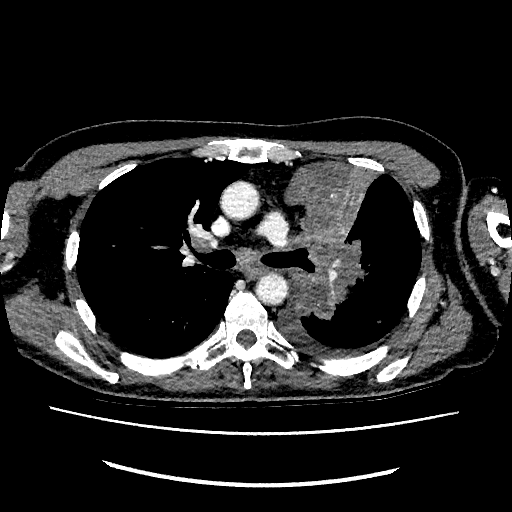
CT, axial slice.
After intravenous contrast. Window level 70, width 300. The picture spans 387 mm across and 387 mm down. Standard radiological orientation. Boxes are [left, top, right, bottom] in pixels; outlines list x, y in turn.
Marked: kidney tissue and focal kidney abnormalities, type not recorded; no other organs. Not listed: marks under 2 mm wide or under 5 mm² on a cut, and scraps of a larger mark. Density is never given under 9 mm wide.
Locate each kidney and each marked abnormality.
The slice lies above the level of the kidney, by roughly 18 cm; no kidney tissue is cut.